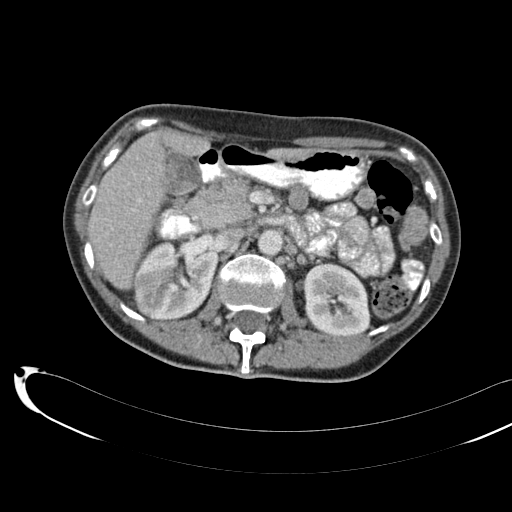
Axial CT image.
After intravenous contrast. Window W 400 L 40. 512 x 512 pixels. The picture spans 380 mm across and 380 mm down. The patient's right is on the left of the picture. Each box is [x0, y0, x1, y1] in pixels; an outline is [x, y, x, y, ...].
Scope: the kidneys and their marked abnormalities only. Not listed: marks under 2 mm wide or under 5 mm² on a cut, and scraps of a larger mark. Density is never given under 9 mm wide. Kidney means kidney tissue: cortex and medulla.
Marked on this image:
Right kidney tissue: outline [160, 244, 171, 244, 174, 247, 177, 267, 174, 270, 172, 281, 176, 284, 177, 288, 177, 284, 179, 287, 183, 287, 183, 289, 184, 280, 188, 282, 191, 279, 193, 275, 194, 257, 201, 256, 202, 254, 209, 252, 216, 252, 217, 255, 216, 271, 214, 272, 212, 284, 210, 285, 210, 290, 207, 293, 206, 298, 202, 301, 201, 305, 193, 313, 188, 314, 185, 317, 172, 319, 154, 319, 137, 309, 136, 285, 141, 287, 139, 289, 142, 290, 164, 291, 170, 288, 165, 285, 169, 283, 165, 278, 167, 276, 166, 276, 141, 275, 141, 277, 136, 278, 137, 269, 140, 267, 141, 263, 146, 258, 148, 253]. The left renal parenchyma is at [303, 262, 373, 337]; the slice crosses its lower pole.
[{"finding": "focal lesion", "kidney": "right", "site": "lateral part", "size": "26 mm", "density": "mean about 80 HU", "location": "[135, 274, 171, 292]"}]
The left kidney shows no marked focal lesion here.